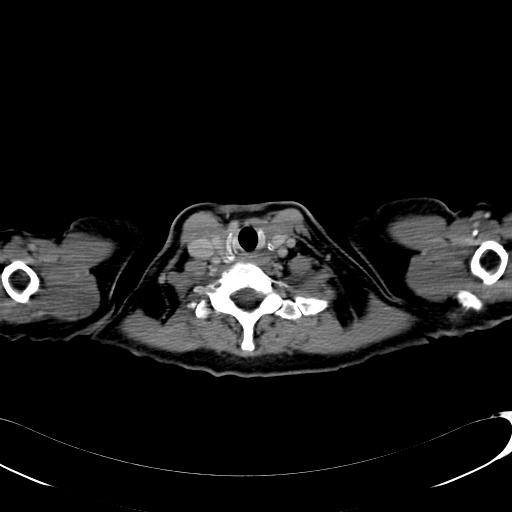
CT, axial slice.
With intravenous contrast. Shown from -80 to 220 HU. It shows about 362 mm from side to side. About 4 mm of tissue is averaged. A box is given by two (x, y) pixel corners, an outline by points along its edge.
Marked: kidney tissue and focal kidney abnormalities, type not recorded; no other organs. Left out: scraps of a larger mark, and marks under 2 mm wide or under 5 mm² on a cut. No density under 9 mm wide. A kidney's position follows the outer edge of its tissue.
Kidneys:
This slice is about 23 cm above the level of the kidneys and shows no kidney.